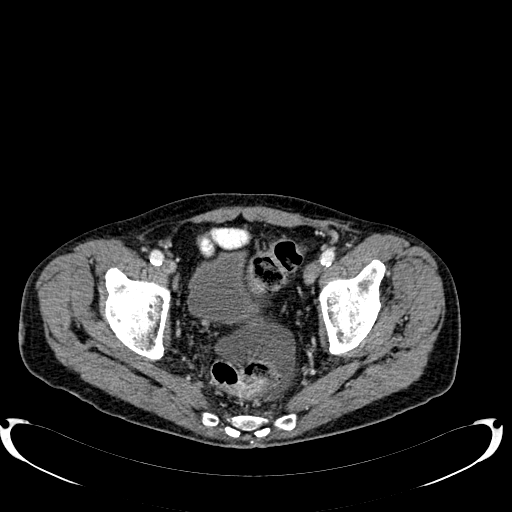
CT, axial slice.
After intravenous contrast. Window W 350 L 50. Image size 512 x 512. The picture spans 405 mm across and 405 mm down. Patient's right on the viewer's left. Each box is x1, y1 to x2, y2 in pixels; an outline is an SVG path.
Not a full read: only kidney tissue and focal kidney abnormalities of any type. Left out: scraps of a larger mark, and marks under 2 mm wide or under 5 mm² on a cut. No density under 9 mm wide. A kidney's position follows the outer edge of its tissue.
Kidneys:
No kidney is on this slice, which lies roughly 12 cm below the level of the kidney.